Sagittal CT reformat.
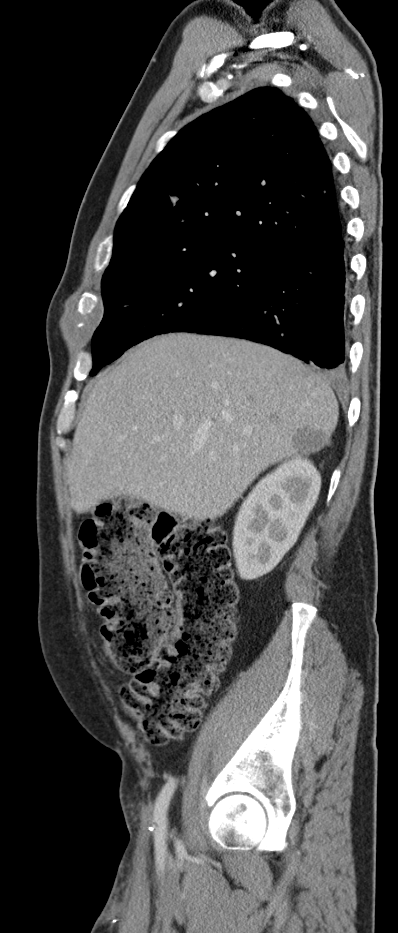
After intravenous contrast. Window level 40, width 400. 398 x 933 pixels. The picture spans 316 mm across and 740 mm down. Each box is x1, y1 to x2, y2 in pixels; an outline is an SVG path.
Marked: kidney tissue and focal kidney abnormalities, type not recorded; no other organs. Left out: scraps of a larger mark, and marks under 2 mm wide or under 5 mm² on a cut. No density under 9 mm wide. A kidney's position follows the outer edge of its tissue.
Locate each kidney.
Right kidney tissue: x1=230 y1=457 x2=323 y2=582.
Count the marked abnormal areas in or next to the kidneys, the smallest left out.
None to list on this cut.